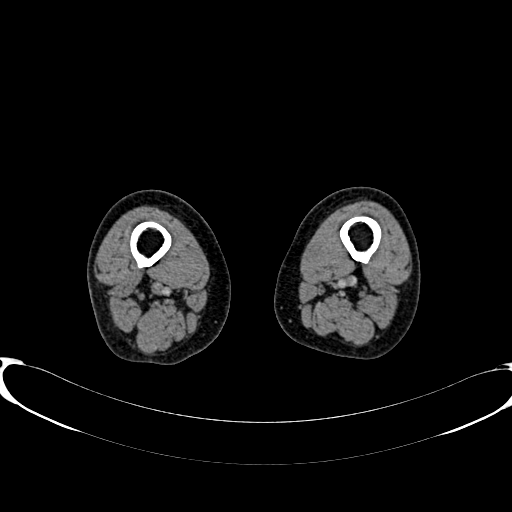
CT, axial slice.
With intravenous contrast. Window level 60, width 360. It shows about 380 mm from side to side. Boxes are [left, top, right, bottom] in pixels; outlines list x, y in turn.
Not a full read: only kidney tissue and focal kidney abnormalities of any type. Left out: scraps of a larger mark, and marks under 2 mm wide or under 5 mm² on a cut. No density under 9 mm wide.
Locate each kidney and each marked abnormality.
This slice is roughly 45 cm below the level of the kidneys and shows no kidney.